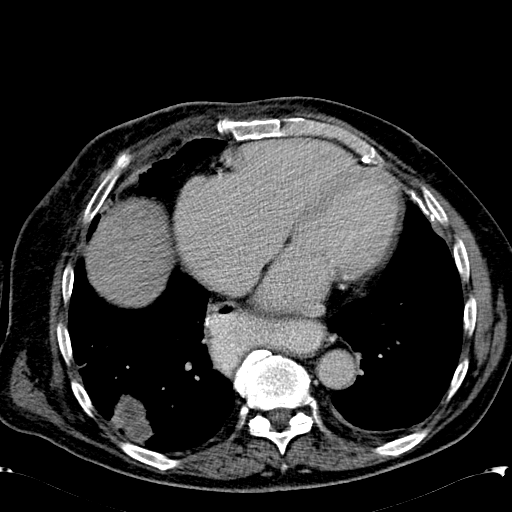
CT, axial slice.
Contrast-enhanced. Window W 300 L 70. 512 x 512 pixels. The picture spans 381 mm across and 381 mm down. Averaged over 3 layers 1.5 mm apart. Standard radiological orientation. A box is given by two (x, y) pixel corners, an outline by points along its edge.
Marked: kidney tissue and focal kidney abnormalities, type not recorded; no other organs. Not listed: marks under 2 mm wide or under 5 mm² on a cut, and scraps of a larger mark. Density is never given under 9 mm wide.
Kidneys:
The slice lies above the level of the kidneys, by about 8 cm; no kidney tissue is cut.